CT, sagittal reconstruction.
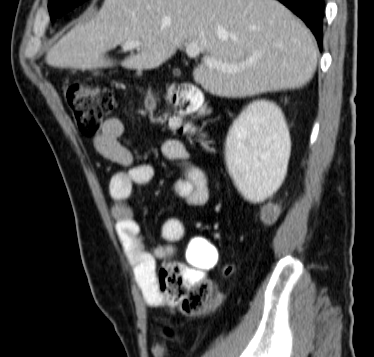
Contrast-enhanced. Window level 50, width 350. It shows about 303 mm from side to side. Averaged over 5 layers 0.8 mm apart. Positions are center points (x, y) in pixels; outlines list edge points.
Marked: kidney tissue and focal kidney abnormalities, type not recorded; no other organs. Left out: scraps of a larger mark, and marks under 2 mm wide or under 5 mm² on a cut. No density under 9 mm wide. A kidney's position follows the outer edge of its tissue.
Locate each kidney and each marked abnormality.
Right kidney tissue: outline (258, 99) (270, 100) (283, 114) (285, 122) (288, 127) (291, 142) (291, 152) (288, 160) (287, 171) (281, 184) (275, 192) (266, 198) (266, 200) (253, 202) (246, 199) (236, 187) (228, 170) (225, 151) (226, 141) (235, 120) (247, 106).
No focal abnormality is marked in the right kidney on this image.